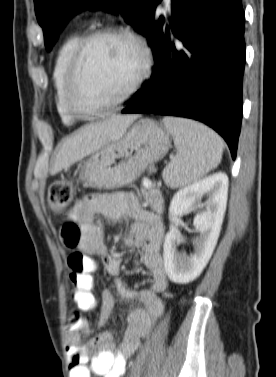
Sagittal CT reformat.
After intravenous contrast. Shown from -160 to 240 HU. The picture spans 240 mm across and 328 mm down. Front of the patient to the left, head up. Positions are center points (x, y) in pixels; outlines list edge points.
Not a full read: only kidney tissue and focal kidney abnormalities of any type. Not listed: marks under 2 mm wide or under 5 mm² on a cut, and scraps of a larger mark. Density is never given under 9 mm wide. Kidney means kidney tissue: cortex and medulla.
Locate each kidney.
Left kidney tissue: outline (219, 171) (224, 171) (228, 177) (229, 187) (227, 210) (223, 218) (215, 250) (211, 260) (197, 279) (188, 284) (175, 284) (169, 279) (163, 266) (163, 245) (166, 233) (172, 228) (176, 228) (180, 231) (180, 245) (177, 248) (177, 250) (178, 253) (184, 257) (187, 255) (192, 255) (194, 253) (194, 247) (201, 236) (201, 233) (194, 227) (194, 217) (197, 212) (196, 210) (192, 212) (185, 212) (179, 224) (170, 224) (169, 210) (171, 206) (171, 200) (173, 195) (177, 192) (177, 190).
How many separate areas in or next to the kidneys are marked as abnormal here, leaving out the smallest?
None to list on this cut.